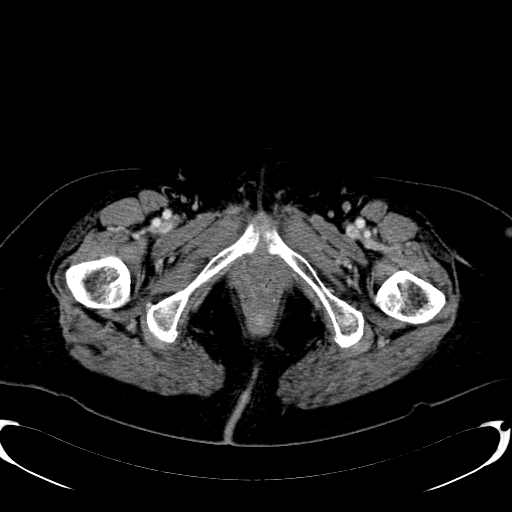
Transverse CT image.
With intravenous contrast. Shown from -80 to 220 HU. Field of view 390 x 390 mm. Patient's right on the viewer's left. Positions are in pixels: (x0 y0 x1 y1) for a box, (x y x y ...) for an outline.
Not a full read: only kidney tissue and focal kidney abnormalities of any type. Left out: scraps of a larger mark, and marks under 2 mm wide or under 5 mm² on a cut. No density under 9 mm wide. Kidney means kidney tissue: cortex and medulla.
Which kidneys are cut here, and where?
No kidney is on this slice, which lies roughly 21 cm below the level of the kidney.
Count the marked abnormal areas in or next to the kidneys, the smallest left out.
None.